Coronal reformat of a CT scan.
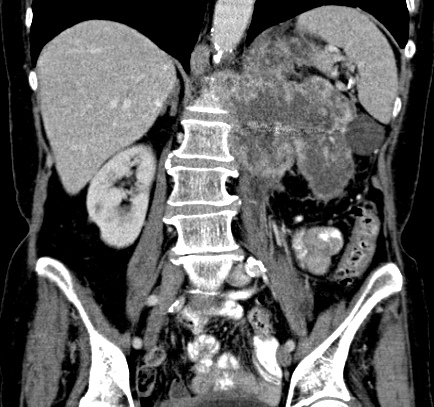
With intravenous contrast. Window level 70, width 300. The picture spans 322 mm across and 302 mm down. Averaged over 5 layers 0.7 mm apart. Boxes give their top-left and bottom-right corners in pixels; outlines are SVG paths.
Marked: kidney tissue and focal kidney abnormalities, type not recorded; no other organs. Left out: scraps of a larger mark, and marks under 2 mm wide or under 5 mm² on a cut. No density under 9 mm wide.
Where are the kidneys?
Right kidney x1=84 y1=144 x2=157 y2=249. The left kidney is absent.
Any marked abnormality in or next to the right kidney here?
No. No abnormality is recorded in the right kidney on this cut.
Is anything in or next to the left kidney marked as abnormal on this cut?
No.